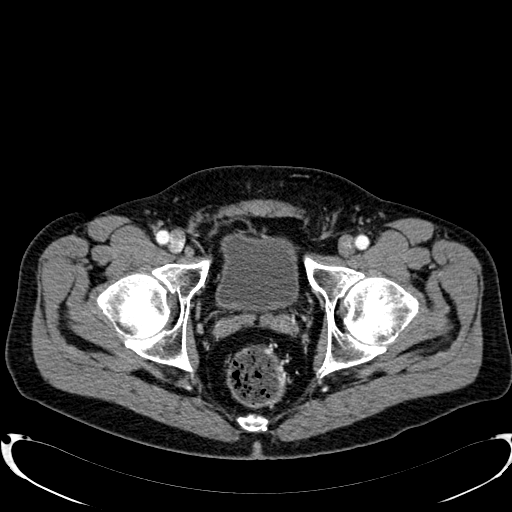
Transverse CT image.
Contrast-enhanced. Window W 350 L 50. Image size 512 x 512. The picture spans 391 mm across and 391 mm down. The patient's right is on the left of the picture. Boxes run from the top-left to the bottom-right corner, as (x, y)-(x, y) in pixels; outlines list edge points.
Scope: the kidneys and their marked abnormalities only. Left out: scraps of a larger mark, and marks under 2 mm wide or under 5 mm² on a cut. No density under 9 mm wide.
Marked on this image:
This slice is roughly 16 cm below the level of the kidney and shows no kidney.